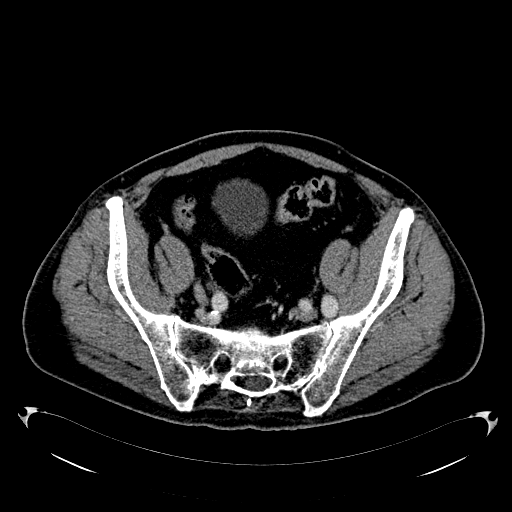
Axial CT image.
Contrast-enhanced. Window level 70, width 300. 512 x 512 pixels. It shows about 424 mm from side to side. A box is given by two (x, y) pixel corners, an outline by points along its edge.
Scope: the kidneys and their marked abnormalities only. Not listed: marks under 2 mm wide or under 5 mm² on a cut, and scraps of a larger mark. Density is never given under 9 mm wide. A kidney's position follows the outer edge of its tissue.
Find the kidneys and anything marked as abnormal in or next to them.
No kidney is on this slice, which lies roughly 9 cm below the level of the kidney.